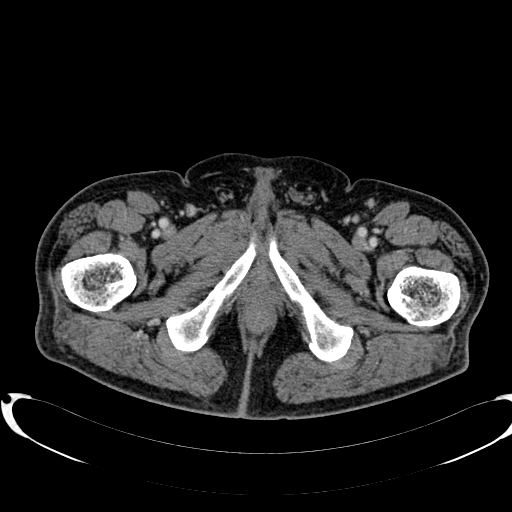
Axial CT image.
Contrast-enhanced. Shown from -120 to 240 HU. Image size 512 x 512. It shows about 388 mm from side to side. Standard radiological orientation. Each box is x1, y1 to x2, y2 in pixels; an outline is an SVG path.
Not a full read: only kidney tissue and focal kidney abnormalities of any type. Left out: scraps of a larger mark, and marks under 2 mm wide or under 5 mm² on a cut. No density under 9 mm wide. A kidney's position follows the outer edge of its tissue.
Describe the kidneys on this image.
This slice is roughly 20 cm below the level of the kidneys and shows no kidney.